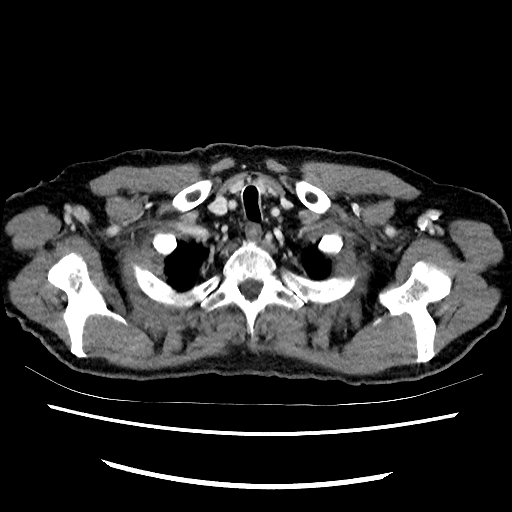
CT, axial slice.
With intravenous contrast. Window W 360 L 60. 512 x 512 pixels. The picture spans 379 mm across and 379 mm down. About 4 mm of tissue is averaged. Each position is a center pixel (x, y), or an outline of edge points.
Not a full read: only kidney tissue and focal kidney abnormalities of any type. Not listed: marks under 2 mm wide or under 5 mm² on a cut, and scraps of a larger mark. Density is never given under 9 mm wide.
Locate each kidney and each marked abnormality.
This slice is about 27 cm above the level of the kidneys and shows no kidney.